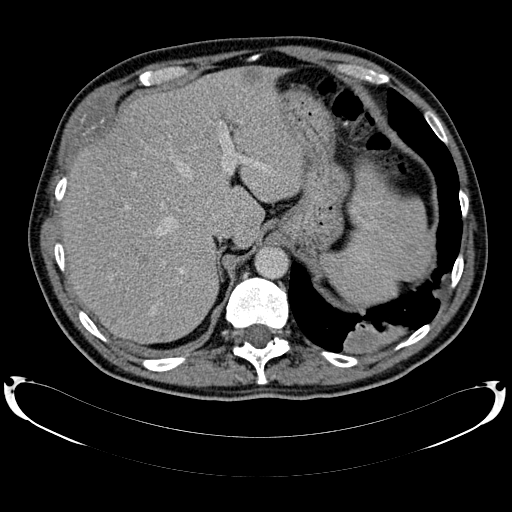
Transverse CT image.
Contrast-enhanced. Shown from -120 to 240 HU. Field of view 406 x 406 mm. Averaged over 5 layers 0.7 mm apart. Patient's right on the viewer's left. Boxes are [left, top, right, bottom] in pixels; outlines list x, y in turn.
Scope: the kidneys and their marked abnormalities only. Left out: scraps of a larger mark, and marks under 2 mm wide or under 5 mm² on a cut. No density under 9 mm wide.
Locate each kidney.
No kidney is on this slice, which lies less than 3 cm above the level of the kidneys.
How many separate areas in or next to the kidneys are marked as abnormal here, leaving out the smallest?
None.